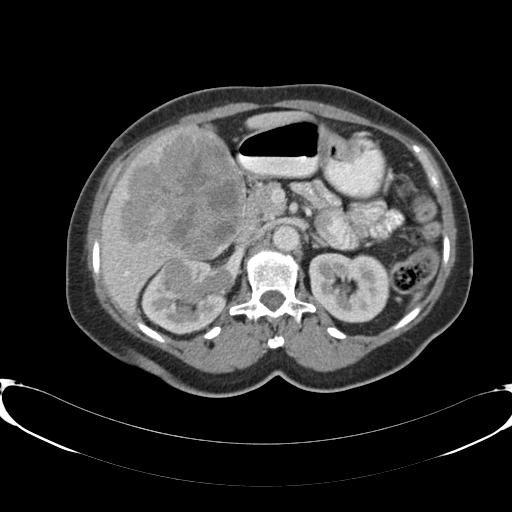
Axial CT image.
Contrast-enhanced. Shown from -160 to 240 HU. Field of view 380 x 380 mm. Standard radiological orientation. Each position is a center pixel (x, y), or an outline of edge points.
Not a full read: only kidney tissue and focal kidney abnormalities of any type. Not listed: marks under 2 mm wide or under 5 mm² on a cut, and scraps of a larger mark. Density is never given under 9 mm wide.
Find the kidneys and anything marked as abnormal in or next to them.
Right kidney tissue: outline (185, 261) (205, 262) (213, 266) (216, 270) (228, 271) (231, 279) (231, 286) (224, 298) (224, 307) (222, 311) (209, 324) (204, 325) (207, 327) (201, 327) (197, 330) (185, 334) (175, 334) (170, 331) (167, 331) (168, 330) (166, 328) (153, 322) (150, 319) (143, 309) (143, 297) (149, 285) (163, 270) (164, 285) (171, 292) (179, 295) (184, 295) (192, 291) (196, 285) (196, 277) (188, 269), at the level of its interpolar region. Left kidney tissue: outline (326, 253) (343, 255) (351, 260) (355, 259) (358, 256) (368, 256) (379, 261) (383, 265) (388, 276) (388, 299) (385, 303) (383, 310) (371, 321) (341, 321) (340, 319) (335, 318) (333, 315) (331, 315) (314, 298) (313, 293) (311, 292) (309, 274) (310, 263) (314, 257).
| Finding and side | Description | Size on this cut | Attenuation | Position |
|---|---|---|---|---|
| focal abnormality, right kidney | anterior part | 28 by 24 mm | average density 65 HU | outline (169, 262) (185, 262) (187, 264) (188, 268) (196, 276) (195, 282) (196, 286) (193, 291) (185, 295) (178, 295) (170, 292) (164, 286) (163, 283) (164, 268) (166, 264) |
No focal abnormality is recorded in the left kidney on this cut.